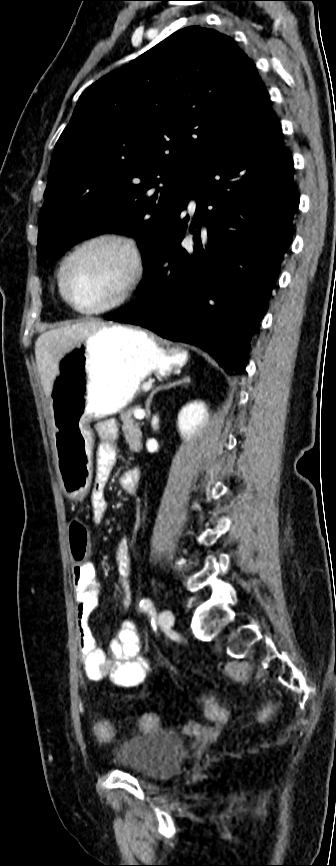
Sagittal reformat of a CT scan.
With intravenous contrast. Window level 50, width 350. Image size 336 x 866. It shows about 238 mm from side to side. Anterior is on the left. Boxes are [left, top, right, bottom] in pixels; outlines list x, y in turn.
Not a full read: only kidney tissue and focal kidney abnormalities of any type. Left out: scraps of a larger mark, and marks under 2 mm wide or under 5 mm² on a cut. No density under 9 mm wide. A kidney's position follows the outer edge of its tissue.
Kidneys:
Left kidney tissue: outline [198, 401, 201, 402, 205, 406, 206, 408, 206, 418, 198, 430, 195, 431, 191, 435, 184, 436, 180, 433, 178, 427, 179, 415, 184, 406, 192, 402].
No focal abnormality is marked in the left kidney on this image.